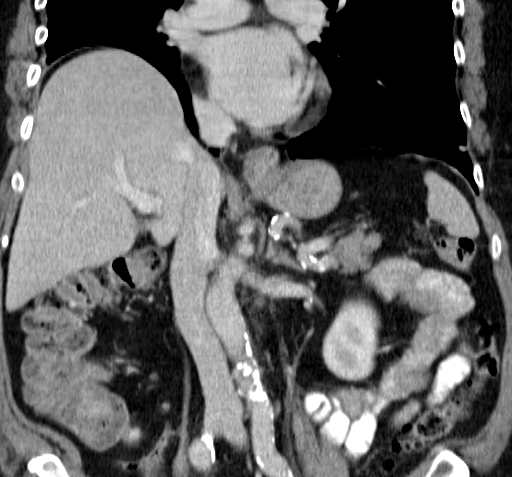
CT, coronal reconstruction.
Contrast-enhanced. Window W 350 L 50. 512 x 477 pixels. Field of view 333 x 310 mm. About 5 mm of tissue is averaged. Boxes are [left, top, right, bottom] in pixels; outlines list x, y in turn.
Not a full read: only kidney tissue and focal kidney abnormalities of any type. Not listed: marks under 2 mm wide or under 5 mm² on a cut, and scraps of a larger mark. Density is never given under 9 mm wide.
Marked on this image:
The right kidney is not seen on this cut. Left kidney tissue: outline [348, 302, 364, 302, 368, 304, 375, 311, 378, 320, 377, 347, 374, 354, 374, 366, 371, 373, 367, 377, 359, 381, 347, 381, 336, 376, 328, 368, 323, 355, 323, 344, 326, 333, 331, 327, 340, 310].
No abnormality is recorded in the left kidney on this cut.